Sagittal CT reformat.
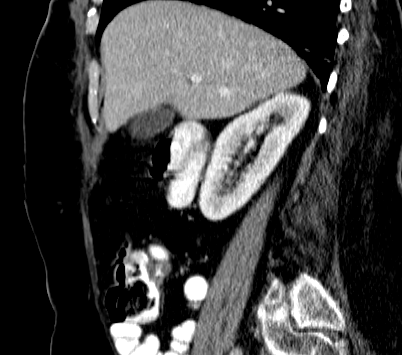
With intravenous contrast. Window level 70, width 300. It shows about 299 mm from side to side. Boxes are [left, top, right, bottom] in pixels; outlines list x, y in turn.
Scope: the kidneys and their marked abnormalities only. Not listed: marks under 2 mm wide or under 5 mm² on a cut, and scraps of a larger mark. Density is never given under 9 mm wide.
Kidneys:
Right kidney tissue: outline [287, 92, 297, 93, 308, 99, 310, 105, 307, 119, 300, 129, 300, 131, 289, 144, 279, 163, 245, 205, 228, 217, 218, 222, 209, 221, 200, 210, 199, 199, 203, 181, 206, 176, 207, 168, 211, 161, 219, 136, 226, 127, 241, 115, 245, 115, 249, 111, 252, 111, 259, 107, 279, 93].
No lesion is recorded in the right kidney on this cut.